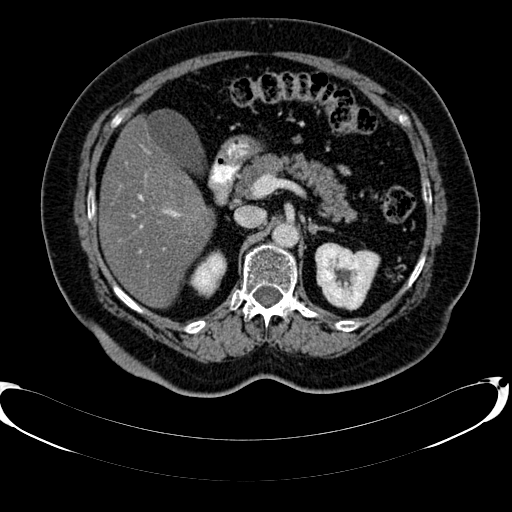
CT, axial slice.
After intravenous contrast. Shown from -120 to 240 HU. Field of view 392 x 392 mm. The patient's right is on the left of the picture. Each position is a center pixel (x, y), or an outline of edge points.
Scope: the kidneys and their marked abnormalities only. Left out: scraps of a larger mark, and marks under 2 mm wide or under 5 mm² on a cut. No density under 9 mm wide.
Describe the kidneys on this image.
Right kidney tissue: outline (216, 252) (219, 252) (222, 255) (226, 265) (224, 276) (218, 288) (208, 294) (210, 296) (205, 296) (204, 294) (202, 294) (193, 287) (192, 277) (199, 266) (211, 254) (214, 254); the slice crosses its upper third. Left kidney tissue: outline (329, 243) (337, 244) (340, 247) (348, 249) (352, 252) (372, 251) (379, 255) (379, 263) (375, 275) (372, 279) (370, 288) (367, 291) (363, 303) (357, 309) (348, 310) (345, 307) (338, 307) (330, 303) (324, 295) (321, 287) (317, 283) (316, 252) (317, 249).
No lesion is recorded in either kidney on this cut.